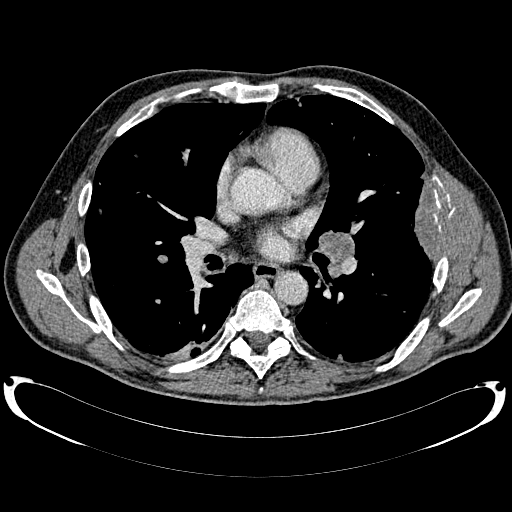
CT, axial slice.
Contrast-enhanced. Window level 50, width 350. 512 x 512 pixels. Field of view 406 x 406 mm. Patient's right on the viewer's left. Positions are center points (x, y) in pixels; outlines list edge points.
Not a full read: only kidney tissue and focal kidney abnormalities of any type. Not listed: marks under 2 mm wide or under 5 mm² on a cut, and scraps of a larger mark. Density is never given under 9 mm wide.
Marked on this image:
The slice lies above the level of the kidneys, by about 14 cm; no kidney tissue is cut.